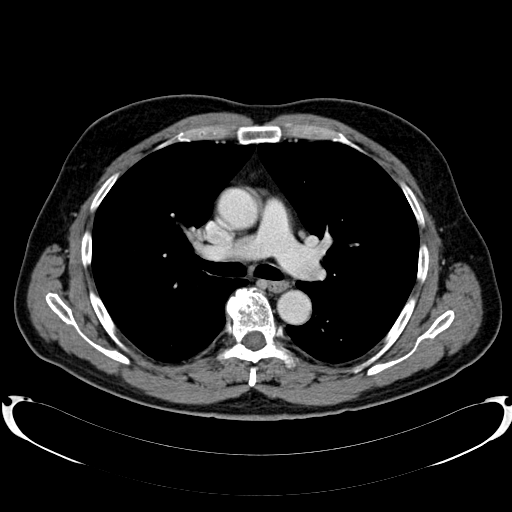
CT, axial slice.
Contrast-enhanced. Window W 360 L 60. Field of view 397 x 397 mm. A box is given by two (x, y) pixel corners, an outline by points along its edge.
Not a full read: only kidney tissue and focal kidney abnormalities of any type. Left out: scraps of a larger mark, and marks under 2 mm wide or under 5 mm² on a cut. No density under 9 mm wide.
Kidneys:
This slice is roughly 17 cm above the level of the kidneys and shows no kidney.